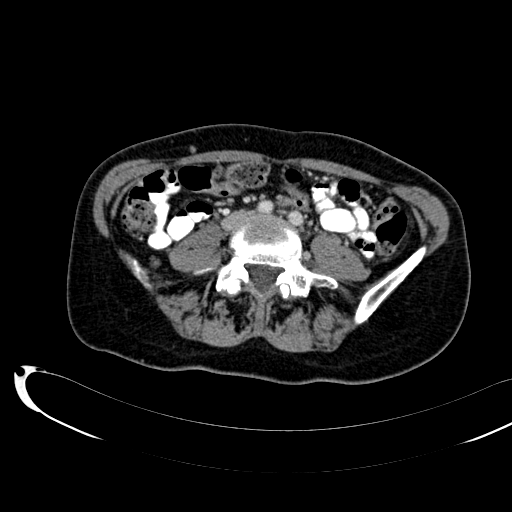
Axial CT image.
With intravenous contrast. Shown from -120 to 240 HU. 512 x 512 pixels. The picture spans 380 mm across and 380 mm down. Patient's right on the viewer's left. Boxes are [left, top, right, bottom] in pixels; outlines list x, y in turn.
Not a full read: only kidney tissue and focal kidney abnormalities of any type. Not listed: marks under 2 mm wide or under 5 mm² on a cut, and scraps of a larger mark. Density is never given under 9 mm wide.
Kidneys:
This slice is roughly 4 cm below the level of the kidneys and shows no kidney.